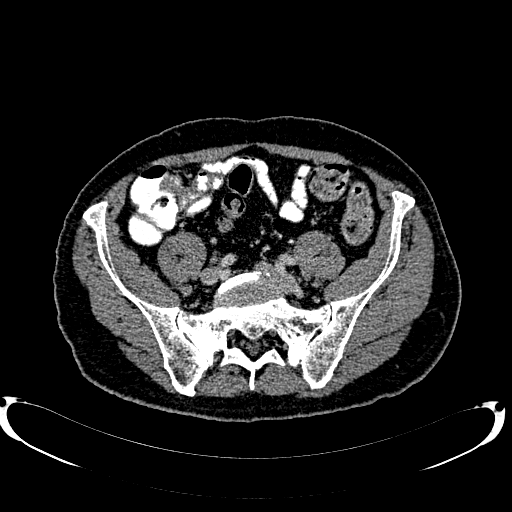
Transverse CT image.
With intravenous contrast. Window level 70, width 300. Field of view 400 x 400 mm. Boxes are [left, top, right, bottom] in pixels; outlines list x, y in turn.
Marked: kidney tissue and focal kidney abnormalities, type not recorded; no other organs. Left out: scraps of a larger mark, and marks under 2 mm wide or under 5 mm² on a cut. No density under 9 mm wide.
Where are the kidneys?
This slice is about 8 cm below the level of the kidneys and shows no kidney.
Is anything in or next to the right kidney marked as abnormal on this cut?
No.
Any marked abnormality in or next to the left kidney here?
No.